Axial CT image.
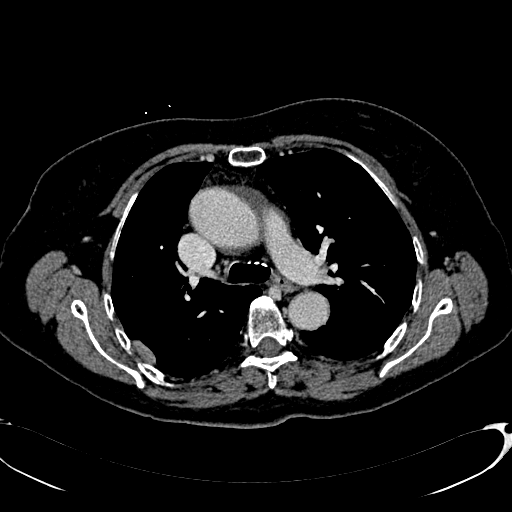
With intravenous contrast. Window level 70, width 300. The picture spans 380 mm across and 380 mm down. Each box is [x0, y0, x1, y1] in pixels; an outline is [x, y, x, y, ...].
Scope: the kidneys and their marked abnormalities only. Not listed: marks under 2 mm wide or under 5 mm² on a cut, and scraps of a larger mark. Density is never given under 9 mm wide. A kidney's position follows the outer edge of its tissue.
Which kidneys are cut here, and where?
This slice is roughly 18 cm above the level of the kidneys and shows no kidney.
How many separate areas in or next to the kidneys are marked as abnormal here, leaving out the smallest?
None.